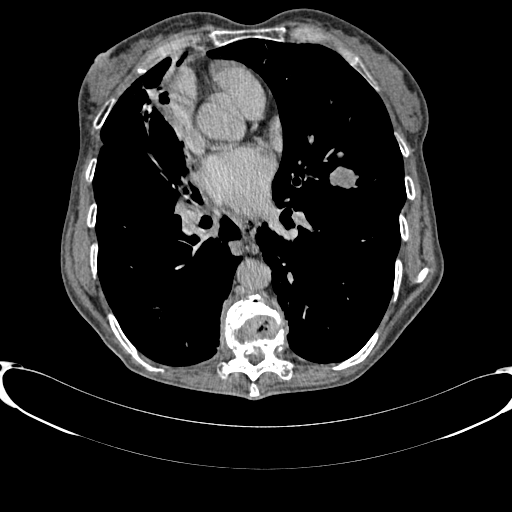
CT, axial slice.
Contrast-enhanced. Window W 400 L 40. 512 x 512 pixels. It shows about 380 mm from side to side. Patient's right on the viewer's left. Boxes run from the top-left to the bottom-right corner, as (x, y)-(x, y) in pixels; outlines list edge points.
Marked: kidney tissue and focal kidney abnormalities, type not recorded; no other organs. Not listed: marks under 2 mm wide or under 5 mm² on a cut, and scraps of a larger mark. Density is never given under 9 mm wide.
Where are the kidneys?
This slice is about 7 cm above the level of the kidneys and shows no kidney.
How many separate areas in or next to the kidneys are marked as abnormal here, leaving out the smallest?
None.